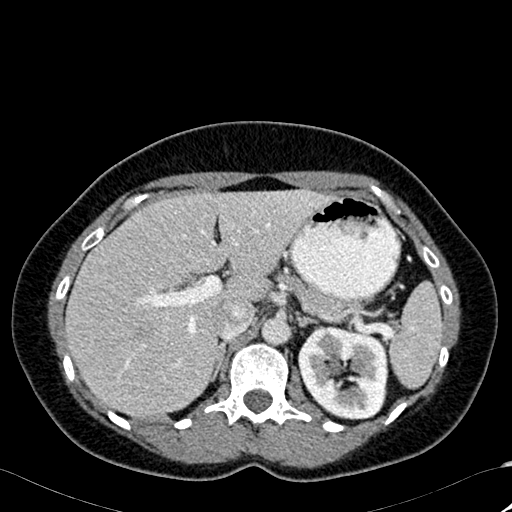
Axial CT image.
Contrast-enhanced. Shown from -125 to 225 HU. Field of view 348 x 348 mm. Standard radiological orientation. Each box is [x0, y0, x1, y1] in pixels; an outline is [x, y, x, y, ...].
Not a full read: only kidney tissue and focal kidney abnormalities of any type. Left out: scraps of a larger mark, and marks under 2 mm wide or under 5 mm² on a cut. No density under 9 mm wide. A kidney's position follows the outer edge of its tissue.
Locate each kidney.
The right kidney is not seen on this cut. The left renal parenchyma is at [297, 326, 389, 420], cut through its upper pole.
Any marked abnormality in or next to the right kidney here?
No.
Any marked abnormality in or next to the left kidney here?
No. No lesion is recorded in the left kidney on this cut.